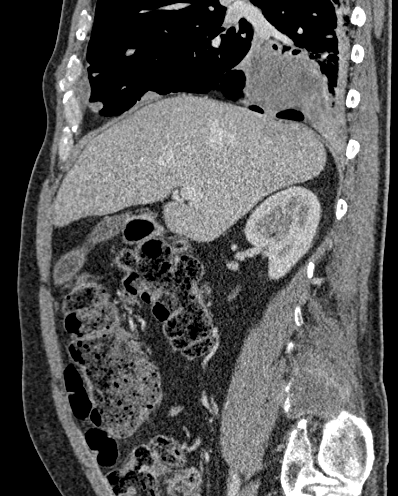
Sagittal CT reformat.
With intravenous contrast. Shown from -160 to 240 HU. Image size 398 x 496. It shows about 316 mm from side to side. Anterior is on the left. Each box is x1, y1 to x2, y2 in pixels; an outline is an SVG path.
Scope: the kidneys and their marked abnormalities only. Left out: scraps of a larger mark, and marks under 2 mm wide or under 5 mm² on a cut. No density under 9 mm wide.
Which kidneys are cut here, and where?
The right renal parenchyma is at x1=242 y1=184 x2=323 y2=281.
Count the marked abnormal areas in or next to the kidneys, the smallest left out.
None.
No lesion is recorded in the right kidney on this cut.